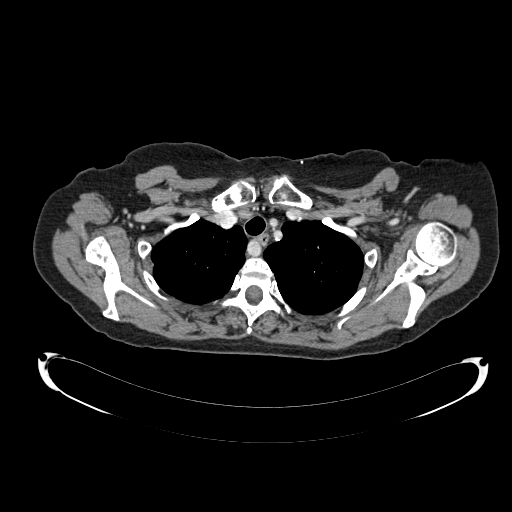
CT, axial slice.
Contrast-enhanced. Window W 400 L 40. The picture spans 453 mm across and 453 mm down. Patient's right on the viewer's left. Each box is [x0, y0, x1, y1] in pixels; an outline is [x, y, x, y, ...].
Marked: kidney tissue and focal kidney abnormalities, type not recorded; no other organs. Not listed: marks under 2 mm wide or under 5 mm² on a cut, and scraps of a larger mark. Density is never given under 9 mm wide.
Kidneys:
The slice lies above the level of the kidneys, by about 24 cm; no kidney tissue is cut.